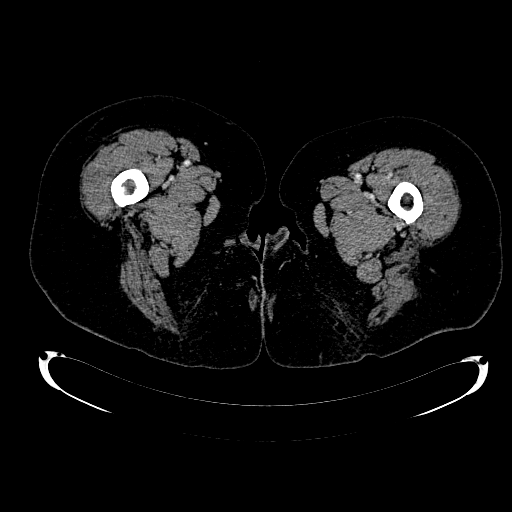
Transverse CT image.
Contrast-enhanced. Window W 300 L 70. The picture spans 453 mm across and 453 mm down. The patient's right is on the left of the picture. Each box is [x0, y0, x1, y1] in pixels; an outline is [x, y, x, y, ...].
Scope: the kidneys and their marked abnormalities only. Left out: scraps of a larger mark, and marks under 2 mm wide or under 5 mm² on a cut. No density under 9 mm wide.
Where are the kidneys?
This slice is roughly 26 cm below the level of the kidneys and shows no kidney.
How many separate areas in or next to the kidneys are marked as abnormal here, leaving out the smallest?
None.